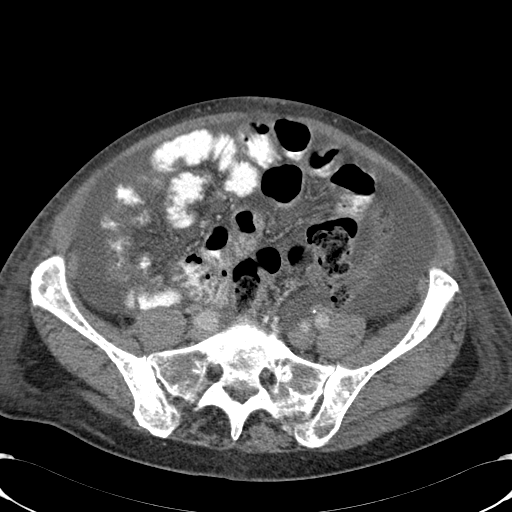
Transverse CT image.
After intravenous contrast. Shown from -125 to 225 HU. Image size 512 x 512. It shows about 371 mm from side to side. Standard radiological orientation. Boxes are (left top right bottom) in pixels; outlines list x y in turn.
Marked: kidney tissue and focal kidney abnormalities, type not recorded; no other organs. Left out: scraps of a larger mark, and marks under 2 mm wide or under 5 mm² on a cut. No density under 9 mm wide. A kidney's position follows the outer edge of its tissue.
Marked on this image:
The slice lies below the level of the kidneys, by about 6 cm; no kidney tissue is cut.